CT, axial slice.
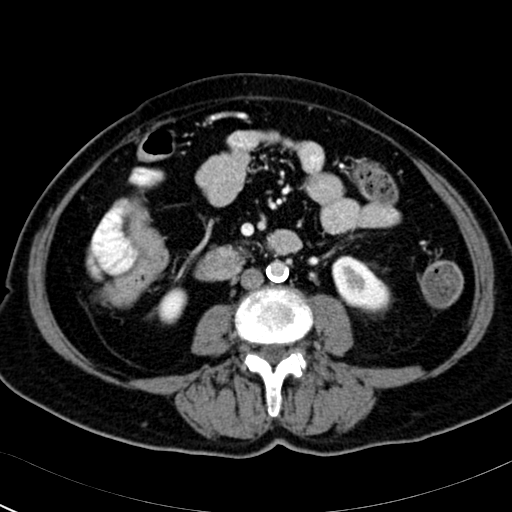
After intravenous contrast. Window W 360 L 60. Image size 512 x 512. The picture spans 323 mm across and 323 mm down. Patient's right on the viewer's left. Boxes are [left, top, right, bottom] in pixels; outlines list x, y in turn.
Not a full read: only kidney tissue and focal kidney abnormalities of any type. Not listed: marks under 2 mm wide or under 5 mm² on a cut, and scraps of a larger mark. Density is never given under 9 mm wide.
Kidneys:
Right kidney [160, 289, 187, 322]; the slice crosses its lower pole. Left kidney [332, 254, 389, 311]; the slice crosses its lower pole.
No focal abnormality is marked in either kidney on this image.